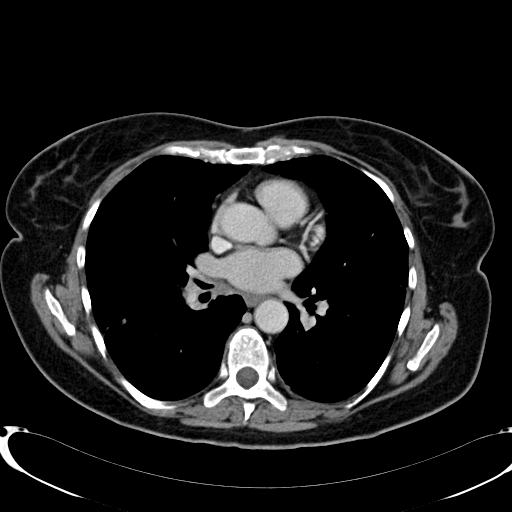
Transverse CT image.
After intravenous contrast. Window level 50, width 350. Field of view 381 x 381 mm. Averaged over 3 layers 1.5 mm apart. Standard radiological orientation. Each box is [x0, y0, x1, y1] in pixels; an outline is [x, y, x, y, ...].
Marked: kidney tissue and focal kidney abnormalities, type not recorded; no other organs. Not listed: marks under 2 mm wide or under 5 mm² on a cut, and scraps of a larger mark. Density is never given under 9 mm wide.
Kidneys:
This slice is about 12 cm above the level of the kidneys and shows no kidney.